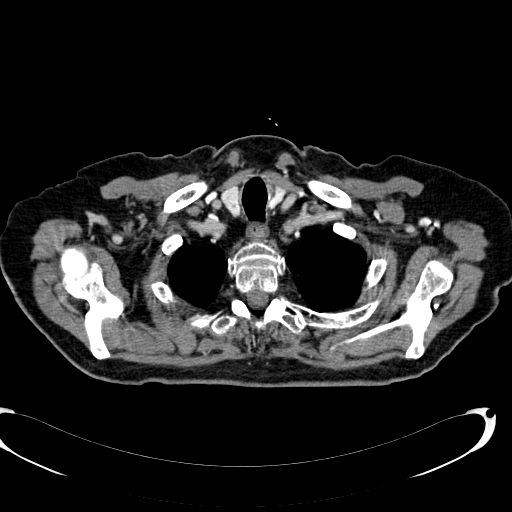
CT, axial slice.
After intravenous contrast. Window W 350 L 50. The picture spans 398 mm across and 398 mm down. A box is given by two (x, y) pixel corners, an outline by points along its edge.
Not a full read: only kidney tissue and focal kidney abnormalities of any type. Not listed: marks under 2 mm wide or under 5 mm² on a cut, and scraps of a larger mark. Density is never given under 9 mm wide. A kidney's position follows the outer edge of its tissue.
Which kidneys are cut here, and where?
This slice is roughly 24 cm above the level of the kidneys and shows no kidney.
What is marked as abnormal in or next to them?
None.